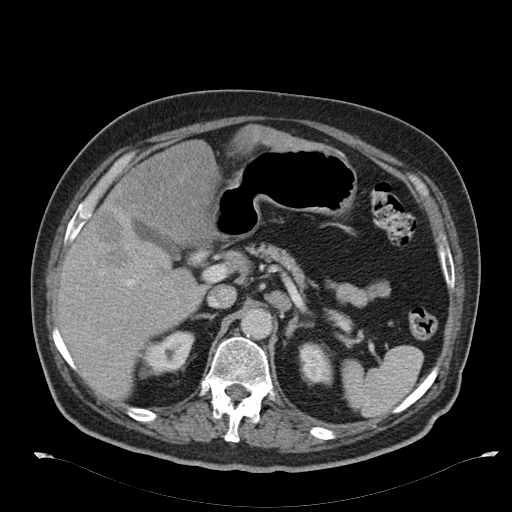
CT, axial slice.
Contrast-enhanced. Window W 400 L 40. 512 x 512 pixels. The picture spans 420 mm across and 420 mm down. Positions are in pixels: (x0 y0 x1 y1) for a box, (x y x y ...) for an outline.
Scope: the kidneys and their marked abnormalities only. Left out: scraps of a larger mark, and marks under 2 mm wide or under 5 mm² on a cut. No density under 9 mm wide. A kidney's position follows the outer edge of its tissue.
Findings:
Right kidney tissue: outline (177 333 186 333 191 335 193 338 193 343 188 358 181 367 153 375 152 369 143 364 147 352 151 347 160 344 170 336), at the level of its upper pole. Left kidney tissue: (298 342 334 386), cut through its upper pole.
The right kidney has a lesion of 13 by 11 mm, posterolateral part, at (137 364 154 381); attenuation near 5 HU, near water density. 9 by 6 mm lesion of the right kidney, at (164 348 175 361). The left kidney has a lesion of 6 by 4 mm, medial part, at (298 360 305 369).